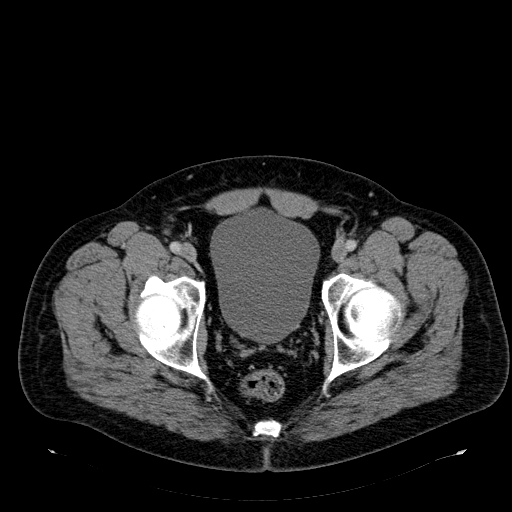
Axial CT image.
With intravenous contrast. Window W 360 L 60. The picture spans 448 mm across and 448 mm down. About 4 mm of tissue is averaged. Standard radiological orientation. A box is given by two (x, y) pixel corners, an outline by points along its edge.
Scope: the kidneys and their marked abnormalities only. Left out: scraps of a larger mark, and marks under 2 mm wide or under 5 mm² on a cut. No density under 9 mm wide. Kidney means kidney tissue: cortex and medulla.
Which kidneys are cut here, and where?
The slice lies below the level of the kidneys, by roughly 20 cm; no kidney tissue is cut.
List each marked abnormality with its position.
None.